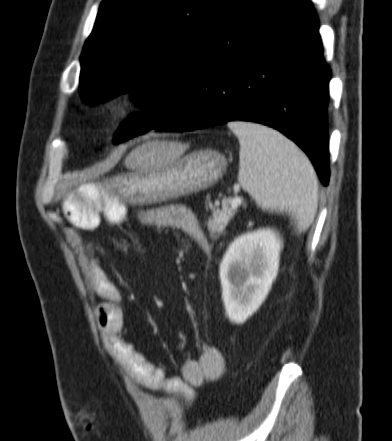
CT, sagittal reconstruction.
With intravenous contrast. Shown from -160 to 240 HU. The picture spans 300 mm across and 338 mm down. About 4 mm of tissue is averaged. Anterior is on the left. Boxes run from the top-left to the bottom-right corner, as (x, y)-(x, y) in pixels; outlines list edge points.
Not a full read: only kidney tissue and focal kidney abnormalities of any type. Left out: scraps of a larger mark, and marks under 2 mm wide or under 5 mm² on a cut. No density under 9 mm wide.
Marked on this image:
Left kidney tissue: outline (261, 229) (274, 231) (279, 236) (281, 242) (281, 251) (279, 255) (278, 274) (262, 305) (245, 322) (236, 324) (232, 322) (227, 317) (226, 314) (220, 280) (220, 263) (228, 249) (228, 246) (237, 237) (245, 233).
18 x 17 mm focal abnormality of the left kidney, anterior part, outline (234, 265) (239, 265) (246, 268) (249, 273) (249, 277) (246, 281) (245, 286) (242, 288) (233, 288) (230, 285) (227, 279) (228, 269); about 30 HU inside, hypodense to the adjacent parenchyma (105 HU).